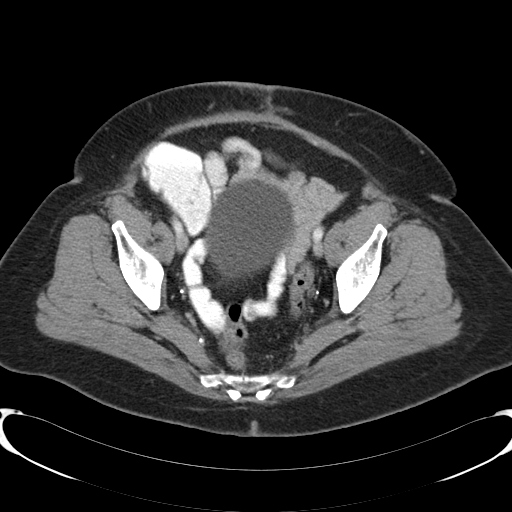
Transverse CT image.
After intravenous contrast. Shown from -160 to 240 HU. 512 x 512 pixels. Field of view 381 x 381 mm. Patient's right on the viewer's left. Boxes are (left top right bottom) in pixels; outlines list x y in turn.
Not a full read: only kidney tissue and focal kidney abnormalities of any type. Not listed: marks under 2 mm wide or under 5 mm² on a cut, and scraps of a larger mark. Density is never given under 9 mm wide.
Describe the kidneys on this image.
The slice lies below the level of the kidneys, by roughly 12 cm; no kidney tissue is cut.